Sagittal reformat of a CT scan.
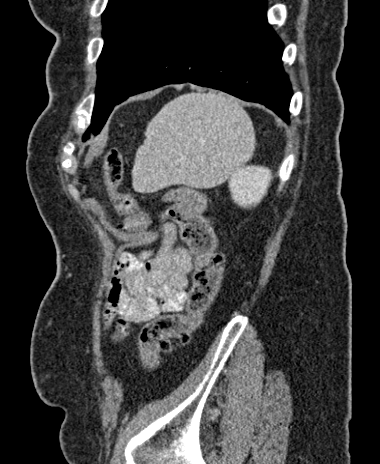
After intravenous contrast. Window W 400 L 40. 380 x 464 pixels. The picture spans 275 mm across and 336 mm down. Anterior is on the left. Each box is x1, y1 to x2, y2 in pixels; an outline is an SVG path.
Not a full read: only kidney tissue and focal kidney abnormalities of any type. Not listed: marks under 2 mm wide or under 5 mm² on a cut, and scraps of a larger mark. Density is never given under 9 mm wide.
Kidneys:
Left kidney tissue: x1=227 y1=163 x2=275 y2=211.
No focal abnormality is marked in the left kidney on this image.